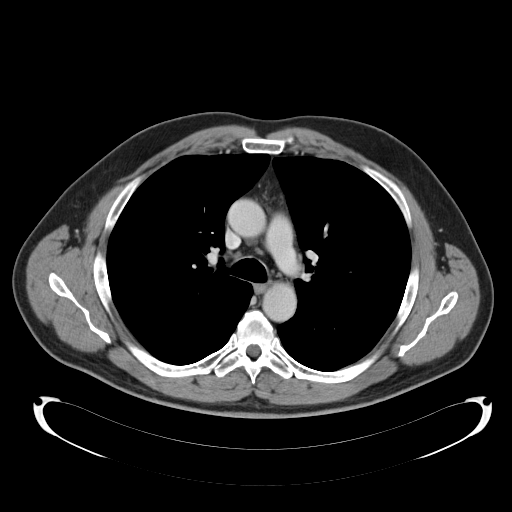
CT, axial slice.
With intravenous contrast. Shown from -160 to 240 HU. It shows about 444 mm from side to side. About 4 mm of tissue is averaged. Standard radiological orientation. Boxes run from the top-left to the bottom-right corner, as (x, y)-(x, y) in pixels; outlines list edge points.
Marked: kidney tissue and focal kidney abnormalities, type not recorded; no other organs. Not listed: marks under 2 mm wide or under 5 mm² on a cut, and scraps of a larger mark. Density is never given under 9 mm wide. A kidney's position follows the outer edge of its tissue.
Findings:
This slice is roughly 19 cm above the level of the kidneys and shows no kidney.